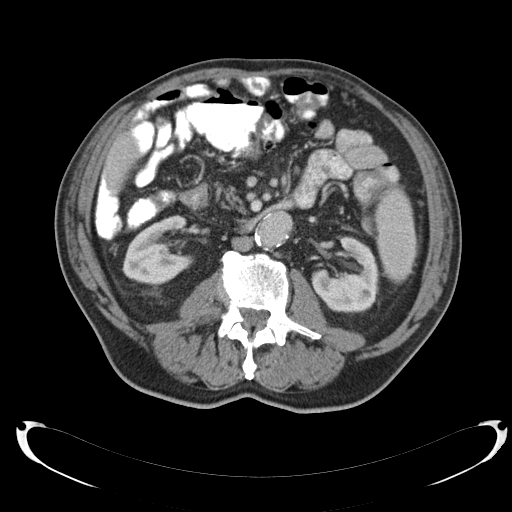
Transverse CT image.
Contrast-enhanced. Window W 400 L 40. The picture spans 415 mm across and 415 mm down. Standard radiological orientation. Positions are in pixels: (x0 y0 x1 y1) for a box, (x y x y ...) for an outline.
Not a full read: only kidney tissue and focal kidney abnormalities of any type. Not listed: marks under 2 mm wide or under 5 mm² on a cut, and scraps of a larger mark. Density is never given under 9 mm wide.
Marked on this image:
Right kidney tissue: outline (173 216 180 216 185 220 186 224 184 228 179 230 181 231 172 231 166 233 160 239 159 242 170 255 184 256 190 259 189 264 184 271 174 279 161 284 141 282 131 278 124 271 123 272 123 265 126 254 134 238 143 230 153 224), cut through its middle third. Left kidney tissue: outline (342 237 357 239 358 241 368 247 371 253 374 255 376 265 378 266 378 291 376 292 375 301 373 305 368 310 365 311 339 312 331 310 327 306 327 304 318 296 312 284 313 274 321 270 327 271 329 277 333 279 340 279 343 278 345 275 357 275 360 273 361 266 356 260 350 257 345 252 341 242 339 241 339 238); the slice crosses its middle third.
The left kidney has an abnormality of 6 by 5 mm, posterolateral part, at (363 289 372 298).
The right kidney shows no marked abnormality here.